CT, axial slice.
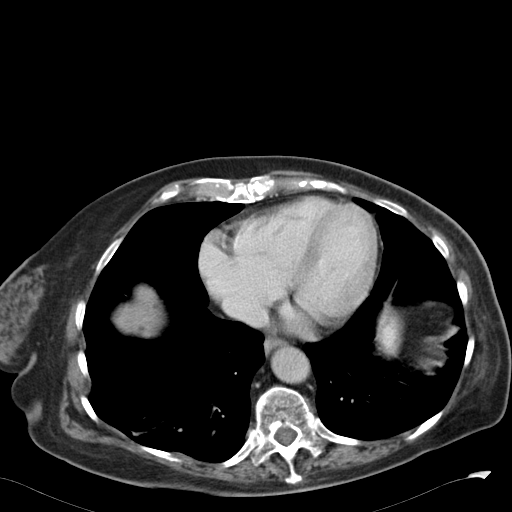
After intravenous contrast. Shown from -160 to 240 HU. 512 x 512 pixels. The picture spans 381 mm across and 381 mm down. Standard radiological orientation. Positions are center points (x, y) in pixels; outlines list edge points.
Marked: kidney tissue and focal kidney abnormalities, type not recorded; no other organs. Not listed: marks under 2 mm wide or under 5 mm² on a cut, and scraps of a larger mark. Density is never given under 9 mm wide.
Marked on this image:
No kidney is on this slice, which lies about 4 cm above the level of the kidneys.